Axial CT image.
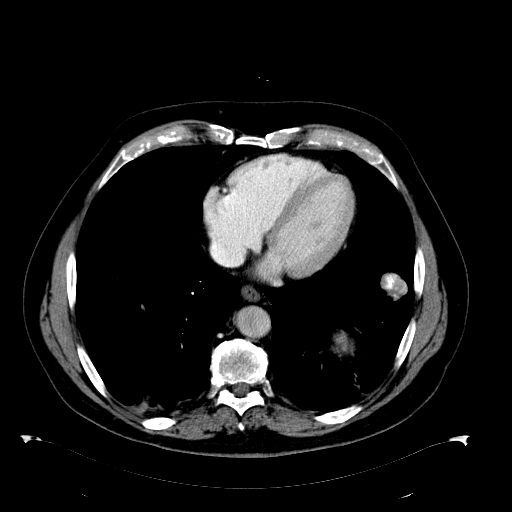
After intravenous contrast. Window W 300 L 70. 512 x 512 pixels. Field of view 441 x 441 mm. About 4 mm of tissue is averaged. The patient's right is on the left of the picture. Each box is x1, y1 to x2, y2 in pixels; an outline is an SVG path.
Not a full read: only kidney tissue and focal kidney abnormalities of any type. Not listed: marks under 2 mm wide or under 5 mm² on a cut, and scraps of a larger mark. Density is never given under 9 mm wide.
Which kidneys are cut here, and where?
No kidney is on this slice, which lies roughly 6 cm above the level of the kidneys.
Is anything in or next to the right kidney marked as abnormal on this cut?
No.
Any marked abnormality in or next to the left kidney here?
No.